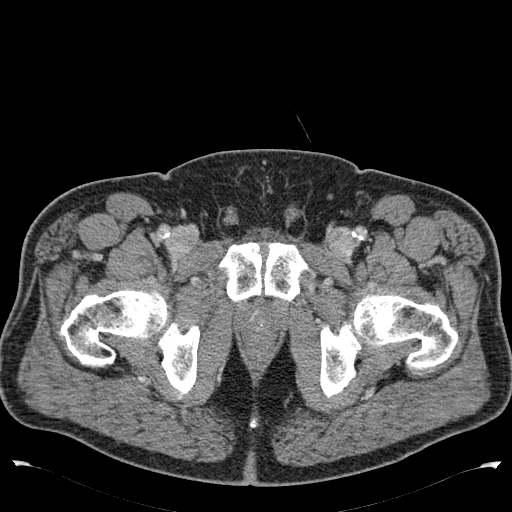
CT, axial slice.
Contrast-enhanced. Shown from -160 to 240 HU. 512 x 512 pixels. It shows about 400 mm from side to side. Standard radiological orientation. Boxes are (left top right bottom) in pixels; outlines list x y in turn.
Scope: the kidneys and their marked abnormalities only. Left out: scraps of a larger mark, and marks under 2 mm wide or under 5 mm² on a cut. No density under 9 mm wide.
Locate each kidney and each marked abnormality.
This slice is roughly 20 cm below the level of the kidneys and shows no kidney.